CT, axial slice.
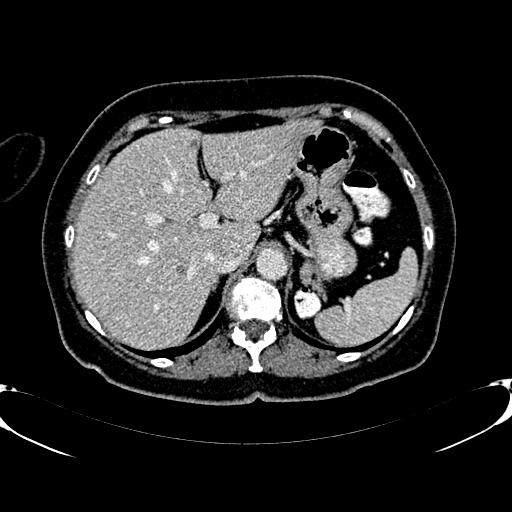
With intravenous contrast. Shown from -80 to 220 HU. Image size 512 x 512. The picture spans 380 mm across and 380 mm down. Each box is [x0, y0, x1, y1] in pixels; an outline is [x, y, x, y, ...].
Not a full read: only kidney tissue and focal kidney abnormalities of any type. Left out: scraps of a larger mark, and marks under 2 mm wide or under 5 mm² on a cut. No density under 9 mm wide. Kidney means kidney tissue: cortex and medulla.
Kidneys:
The slice lies above the level of the kidney, by less than 3 cm; no kidney tissue is cut.